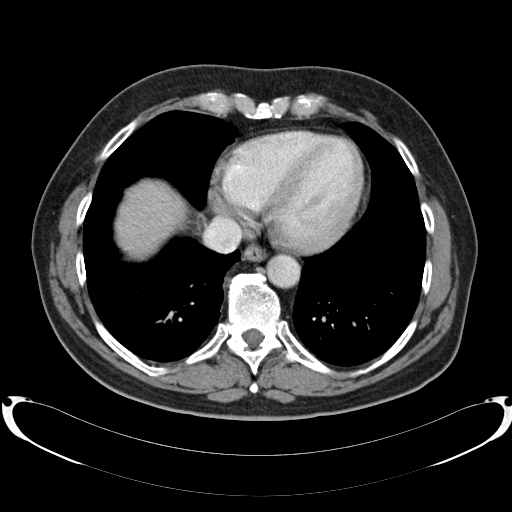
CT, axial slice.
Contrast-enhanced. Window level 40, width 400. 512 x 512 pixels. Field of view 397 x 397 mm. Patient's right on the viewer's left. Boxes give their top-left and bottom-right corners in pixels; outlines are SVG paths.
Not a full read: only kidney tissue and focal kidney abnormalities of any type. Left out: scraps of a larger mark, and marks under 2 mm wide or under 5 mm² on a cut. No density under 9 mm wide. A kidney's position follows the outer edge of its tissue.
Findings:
The slice lies above the level of the kidneys, by about 9 cm; no kidney tissue is cut.